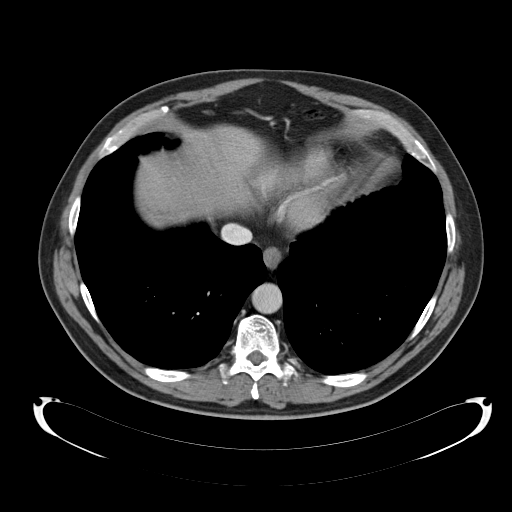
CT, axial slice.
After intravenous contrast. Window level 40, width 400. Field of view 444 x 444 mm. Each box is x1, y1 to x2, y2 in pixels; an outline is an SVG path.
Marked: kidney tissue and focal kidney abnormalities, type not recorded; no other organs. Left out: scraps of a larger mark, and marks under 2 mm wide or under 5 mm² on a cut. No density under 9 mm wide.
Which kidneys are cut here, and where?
The slice lies above the level of the kidneys, by about 8 cm; no kidney tissue is cut.
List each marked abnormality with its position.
None.